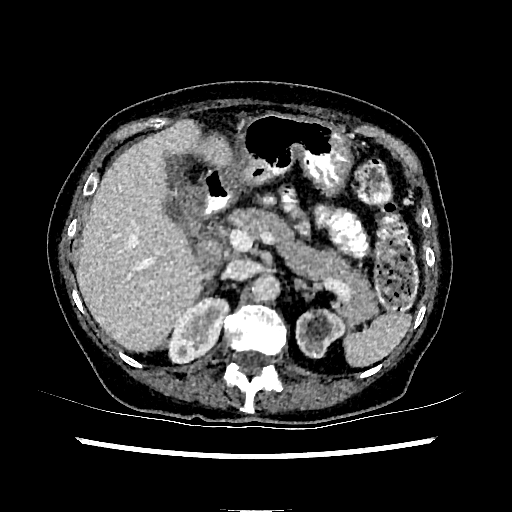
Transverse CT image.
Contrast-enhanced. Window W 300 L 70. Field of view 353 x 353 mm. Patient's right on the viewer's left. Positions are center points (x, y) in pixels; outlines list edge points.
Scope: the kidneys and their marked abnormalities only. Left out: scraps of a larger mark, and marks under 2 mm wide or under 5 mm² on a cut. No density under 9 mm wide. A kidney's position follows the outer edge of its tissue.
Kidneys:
Right kidney tissue: outline (204, 299) (219, 299) (227, 304) (228, 315) (222, 326) (222, 332) (216, 344) (203, 356) (196, 357) (189, 361) (188, 363) (175, 364) (173, 363) (170, 357) (171, 335) (174, 326) (179, 317) (185, 311) (197, 302), at the level of its upper third. Left kidney tissue: outline (316, 310) (329, 310) (344, 324) (345, 329) (343, 334) (341, 334) (334, 340) (326, 348) (324, 353) (319, 358) (314, 359) (301, 351) (299, 345) (297, 344) (296, 322) (302, 313) (314, 314) (307, 327) (308, 333) (313, 340) (320, 341) (327, 332) (327, 324) (322, 318) (318, 318) (316, 316) (318, 312), at the level of its upper third.
No abnormality is recorded in either kidney on this cut.